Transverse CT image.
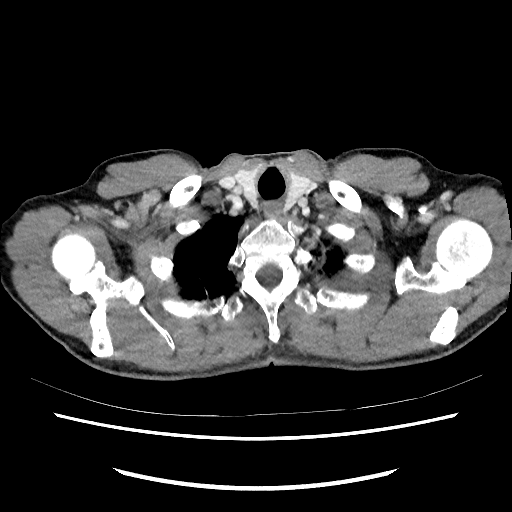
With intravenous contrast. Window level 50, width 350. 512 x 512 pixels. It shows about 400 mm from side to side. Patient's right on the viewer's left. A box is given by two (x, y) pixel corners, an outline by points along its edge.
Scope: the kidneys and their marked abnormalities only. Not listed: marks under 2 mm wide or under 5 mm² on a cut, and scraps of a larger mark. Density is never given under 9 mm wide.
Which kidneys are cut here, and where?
This slice is about 27 cm above the level of the kidneys and shows no kidney.
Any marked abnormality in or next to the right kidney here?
No.
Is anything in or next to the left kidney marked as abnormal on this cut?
No.